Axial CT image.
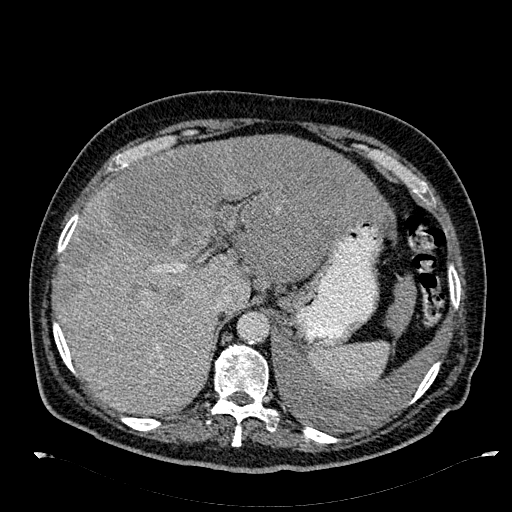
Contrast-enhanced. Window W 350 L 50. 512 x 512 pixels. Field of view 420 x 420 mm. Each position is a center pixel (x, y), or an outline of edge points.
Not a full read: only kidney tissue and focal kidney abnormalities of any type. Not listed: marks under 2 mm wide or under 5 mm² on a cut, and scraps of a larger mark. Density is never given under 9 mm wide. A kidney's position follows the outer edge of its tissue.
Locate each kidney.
The slice lies above the level of the kidneys, by roughly 4 cm; no kidney tissue is cut.
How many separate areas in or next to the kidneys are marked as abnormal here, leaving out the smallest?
None.